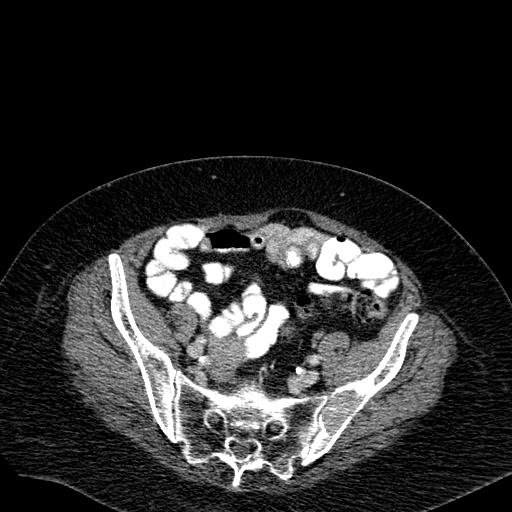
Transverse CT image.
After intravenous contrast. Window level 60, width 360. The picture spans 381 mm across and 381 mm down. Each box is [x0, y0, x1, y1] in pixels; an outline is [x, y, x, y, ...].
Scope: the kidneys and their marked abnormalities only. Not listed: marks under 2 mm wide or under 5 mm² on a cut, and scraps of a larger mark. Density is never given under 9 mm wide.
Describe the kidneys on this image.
No kidney is on this slice, which lies roughly 9 cm below the level of the kidneys.